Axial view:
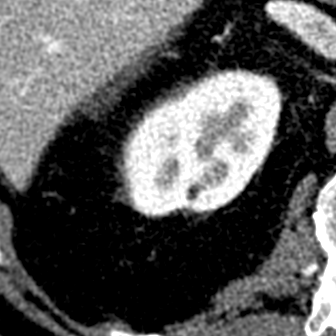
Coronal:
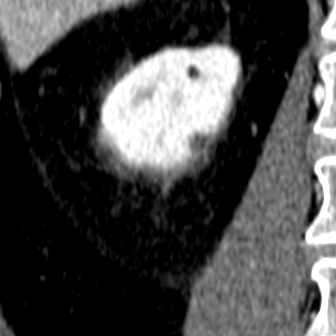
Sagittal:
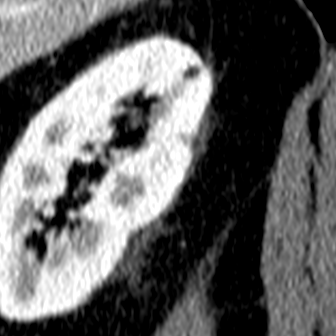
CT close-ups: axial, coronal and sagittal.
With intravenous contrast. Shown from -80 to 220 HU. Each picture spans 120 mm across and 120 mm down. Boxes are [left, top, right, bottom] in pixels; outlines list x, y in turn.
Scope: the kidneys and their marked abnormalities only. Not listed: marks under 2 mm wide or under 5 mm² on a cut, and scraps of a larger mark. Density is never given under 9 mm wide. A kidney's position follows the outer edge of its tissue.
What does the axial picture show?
The right renal parenchyma is at [121, 68, 283, 220], at the level of its upper pole.
Abnormality of the right kidney, posterior part, 0.7 x 0.5 cm, at [184, 183, 204, 204].
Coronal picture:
The right renal parenchyma is at [99, 42, 241, 173].
The right kidney has an abnormality of 0.5 x 0.5 cm, upper pole, at [185, 63, 203, 80]. Right renal abnormality, at [190, 131, 206, 147]; smaller than 5 mm in this plane.
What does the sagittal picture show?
Right kidney [0, 30, 216, 325].
The right kidney has an abnormality of 0.7 x 0.5 cm, posterior upper pole, at [180, 63, 204, 80]. 0.5 x 0.5 cm abnormality of the right kidney, posterior part, at [180, 131, 195, 147].
Axial [184, 183, 204, 204], coronal [185, 63, 203, 80] and sagittal [180, 63, 204, 80] show the same abnormality: right kidney, posterior upper pole, 6 mm wide, 7 mm deep and 5 mm tall on these cuts.